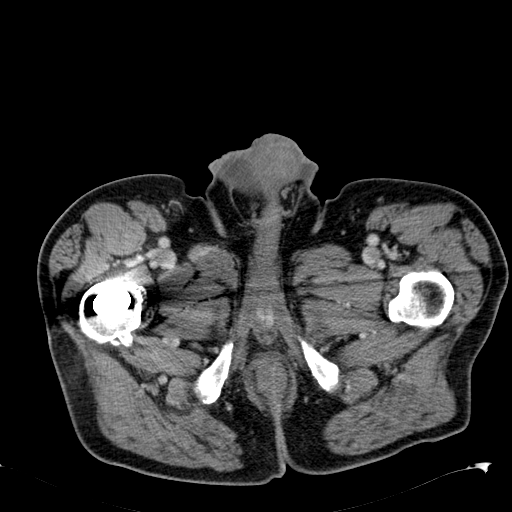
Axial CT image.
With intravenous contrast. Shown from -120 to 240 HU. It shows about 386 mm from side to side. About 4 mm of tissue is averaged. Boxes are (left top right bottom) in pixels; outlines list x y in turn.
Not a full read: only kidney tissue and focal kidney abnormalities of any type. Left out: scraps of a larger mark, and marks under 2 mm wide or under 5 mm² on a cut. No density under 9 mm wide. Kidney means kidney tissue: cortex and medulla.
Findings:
The slice lies below the level of the kidney, by about 21 cm; no kidney tissue is cut.